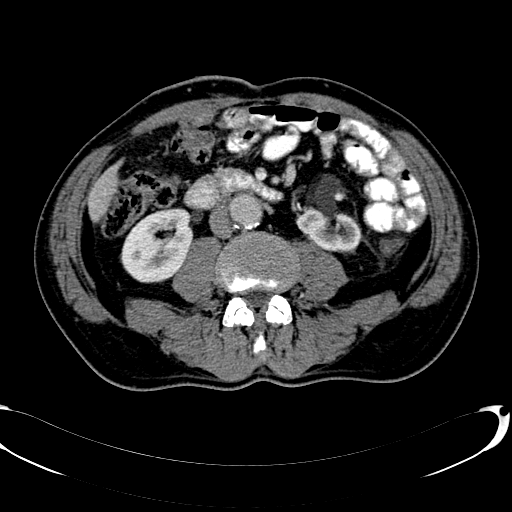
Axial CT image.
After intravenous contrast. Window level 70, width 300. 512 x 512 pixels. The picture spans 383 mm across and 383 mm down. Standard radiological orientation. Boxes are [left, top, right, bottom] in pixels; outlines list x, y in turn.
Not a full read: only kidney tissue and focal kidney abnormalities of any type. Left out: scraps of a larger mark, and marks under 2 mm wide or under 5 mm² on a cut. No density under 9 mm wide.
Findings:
The right renal parenchyma is at [120, 207, 195, 284]. Left kidney [296, 209, 362, 253].
No lesion is recorded in either kidney on this cut.